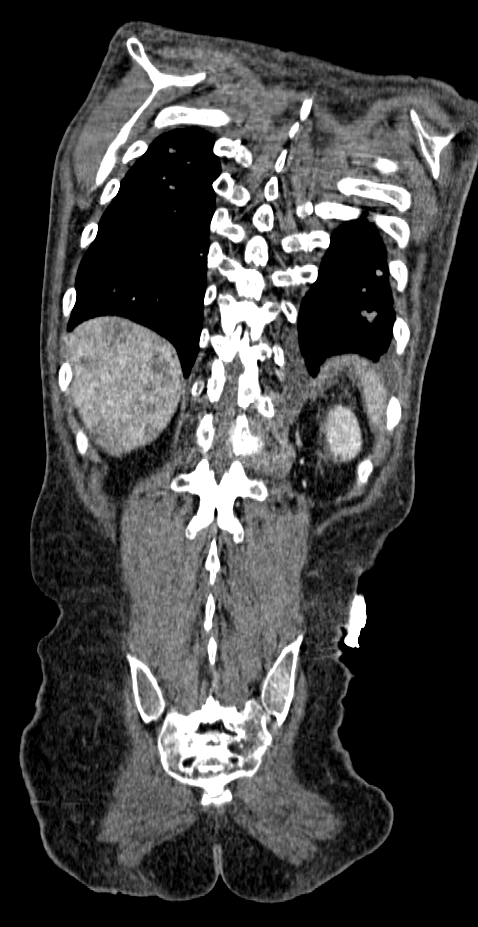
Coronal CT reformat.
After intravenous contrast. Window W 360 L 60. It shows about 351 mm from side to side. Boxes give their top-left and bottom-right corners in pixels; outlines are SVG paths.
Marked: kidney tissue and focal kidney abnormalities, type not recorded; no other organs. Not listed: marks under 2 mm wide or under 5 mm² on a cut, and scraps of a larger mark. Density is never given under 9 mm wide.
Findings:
No right kidney on this image. Left kidney tissue: x1=325 y1=404 x2=362 y2=460.
The left kidney shows no marked focal lesion here.